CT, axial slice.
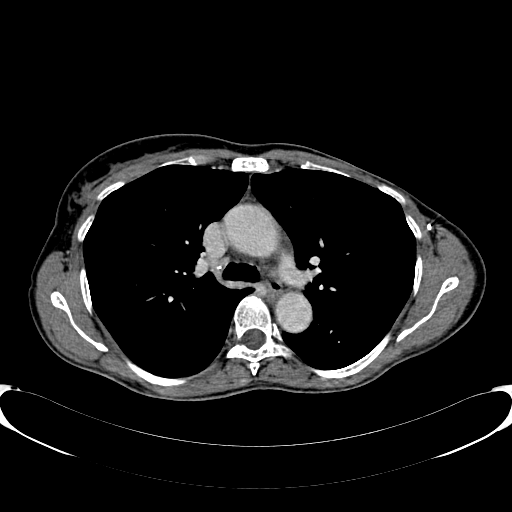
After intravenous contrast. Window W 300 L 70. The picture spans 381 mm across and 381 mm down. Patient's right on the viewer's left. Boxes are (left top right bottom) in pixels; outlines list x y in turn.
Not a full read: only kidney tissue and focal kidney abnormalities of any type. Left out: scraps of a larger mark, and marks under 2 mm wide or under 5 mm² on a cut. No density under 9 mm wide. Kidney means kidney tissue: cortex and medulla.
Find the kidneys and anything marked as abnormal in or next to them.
No kidney is on this slice, which lies about 15 cm above the level of the kidneys.